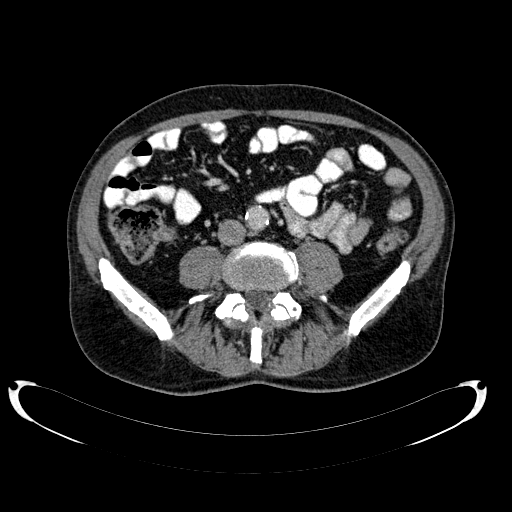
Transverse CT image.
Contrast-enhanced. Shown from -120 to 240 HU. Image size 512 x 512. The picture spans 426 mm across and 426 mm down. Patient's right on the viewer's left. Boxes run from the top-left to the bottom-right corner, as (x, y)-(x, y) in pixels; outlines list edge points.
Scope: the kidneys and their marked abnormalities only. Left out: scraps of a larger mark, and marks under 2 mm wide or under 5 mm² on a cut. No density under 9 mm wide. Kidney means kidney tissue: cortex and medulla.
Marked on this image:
This slice is less than 3 cm below the level of the kidneys and shows no kidney.